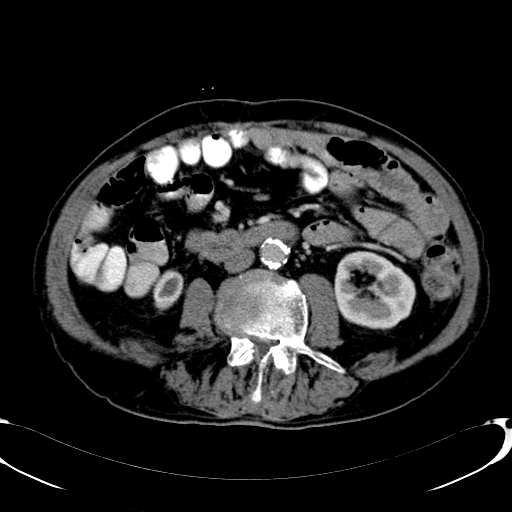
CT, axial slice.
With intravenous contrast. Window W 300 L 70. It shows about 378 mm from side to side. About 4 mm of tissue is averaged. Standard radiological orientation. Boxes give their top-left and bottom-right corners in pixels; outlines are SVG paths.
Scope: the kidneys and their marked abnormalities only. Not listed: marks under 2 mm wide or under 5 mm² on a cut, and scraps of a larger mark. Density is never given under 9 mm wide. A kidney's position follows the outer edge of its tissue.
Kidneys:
The right renal parenchyma is at x1=151 y1=269 x2=186 y2=312; the slice crosses its lower pole. Left kidney tissue: x1=333 y1=250 x2=418 y2=331.
No abnormality is recorded in either kidney on this cut.